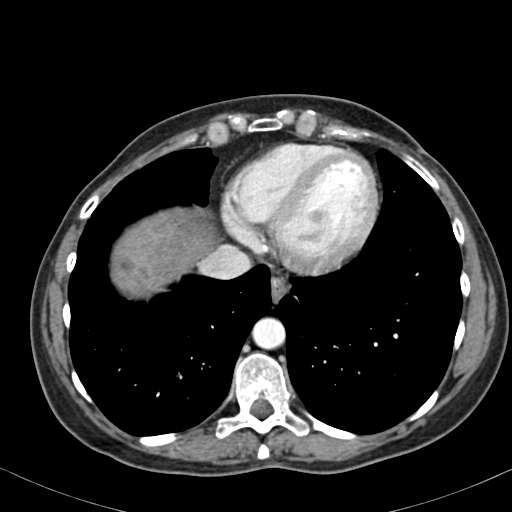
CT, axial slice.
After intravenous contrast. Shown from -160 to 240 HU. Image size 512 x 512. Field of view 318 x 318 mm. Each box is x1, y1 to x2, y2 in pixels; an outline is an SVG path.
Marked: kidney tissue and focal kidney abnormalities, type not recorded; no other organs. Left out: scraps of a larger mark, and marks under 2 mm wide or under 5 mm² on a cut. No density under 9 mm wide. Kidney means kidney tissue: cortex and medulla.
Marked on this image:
No kidney is on this slice, which lies roughly 6 cm above the level of the kidneys.